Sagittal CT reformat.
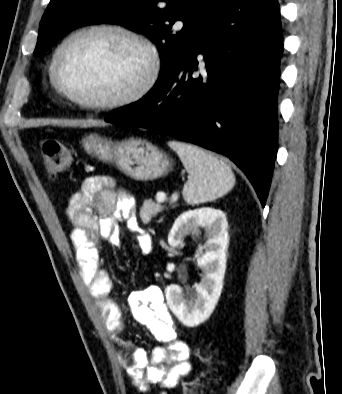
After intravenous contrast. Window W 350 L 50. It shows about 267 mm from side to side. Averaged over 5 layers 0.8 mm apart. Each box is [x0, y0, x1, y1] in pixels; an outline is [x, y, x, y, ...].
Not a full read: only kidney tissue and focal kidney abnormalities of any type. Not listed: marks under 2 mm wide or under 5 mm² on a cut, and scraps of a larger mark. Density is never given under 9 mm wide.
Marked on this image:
Left kidney tissue: outline [202, 207, 218, 209, 226, 214, 230, 223, 229, 253, 227, 257, 223, 289, 216, 306, 203, 323, 197, 327, 188, 328, 182, 324, 173, 314, 167, 303, 167, 299, 164, 291, 167, 286, 175, 284, 180, 286, 189, 295, 192, 295, 195, 292, 196, 286, 200, 283, 200, 271, 198, 258, 208, 238, 208, 233, 205, 230, 201, 229, 200, 234, 188, 236, 186, 238, 184, 246, 181, 247, 170, 246, 168, 244, 168, 236, 173, 223, 181, 213, 199, 209].
No focal abnormality is recorded in the left kidney on this cut.